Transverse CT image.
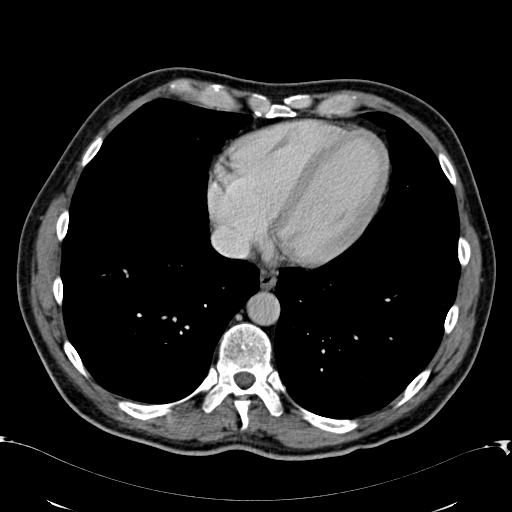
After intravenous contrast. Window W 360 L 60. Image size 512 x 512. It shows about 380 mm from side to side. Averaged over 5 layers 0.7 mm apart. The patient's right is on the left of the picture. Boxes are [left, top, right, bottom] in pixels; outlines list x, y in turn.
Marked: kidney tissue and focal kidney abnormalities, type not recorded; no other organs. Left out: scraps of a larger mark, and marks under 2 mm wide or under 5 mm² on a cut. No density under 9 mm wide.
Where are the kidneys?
No kidney is on this slice, which lies about 5 cm above the level of the kidneys.
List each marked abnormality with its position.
None.